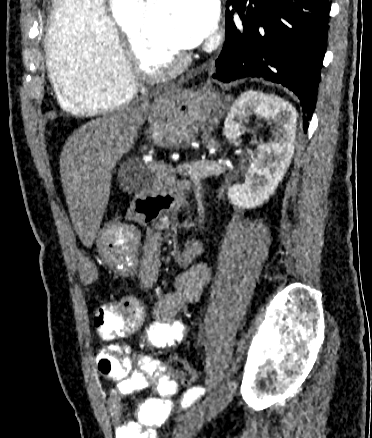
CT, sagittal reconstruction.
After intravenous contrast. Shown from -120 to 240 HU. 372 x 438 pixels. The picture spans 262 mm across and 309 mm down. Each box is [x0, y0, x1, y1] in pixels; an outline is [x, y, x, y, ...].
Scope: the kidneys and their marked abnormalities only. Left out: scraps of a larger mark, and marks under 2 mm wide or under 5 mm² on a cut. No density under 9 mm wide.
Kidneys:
Left kidney tissue: [223, 89, 299, 209].
No focal lesion is recorded in the left kidney on this cut.